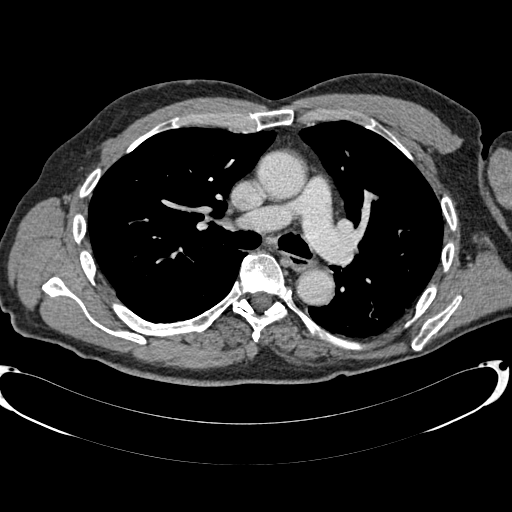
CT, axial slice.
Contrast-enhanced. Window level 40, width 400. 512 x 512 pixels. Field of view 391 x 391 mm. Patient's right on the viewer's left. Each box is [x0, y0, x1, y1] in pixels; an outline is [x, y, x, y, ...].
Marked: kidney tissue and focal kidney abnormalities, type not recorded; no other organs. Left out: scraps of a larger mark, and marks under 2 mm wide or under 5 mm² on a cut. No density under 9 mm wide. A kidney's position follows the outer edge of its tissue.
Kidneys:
The slice lies above the level of the kidneys, by roughly 17 cm; no kidney tissue is cut.